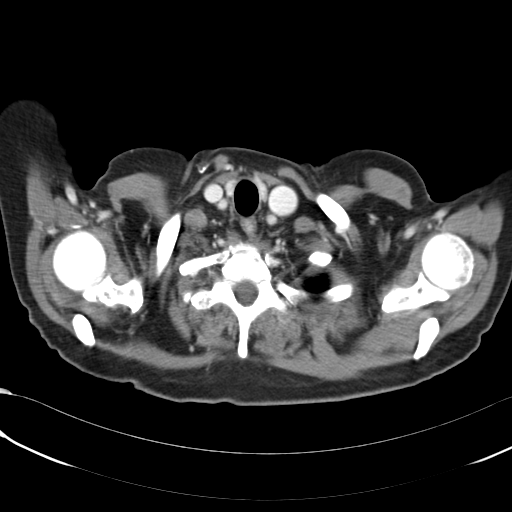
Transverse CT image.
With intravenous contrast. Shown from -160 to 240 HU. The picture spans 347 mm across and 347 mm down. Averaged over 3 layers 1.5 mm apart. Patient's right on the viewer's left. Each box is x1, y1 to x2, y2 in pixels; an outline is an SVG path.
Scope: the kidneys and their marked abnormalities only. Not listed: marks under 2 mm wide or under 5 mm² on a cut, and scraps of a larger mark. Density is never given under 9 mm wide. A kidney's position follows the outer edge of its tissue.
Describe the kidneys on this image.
No kidney is on this slice, which lies about 22 cm above the level of the kidneys.